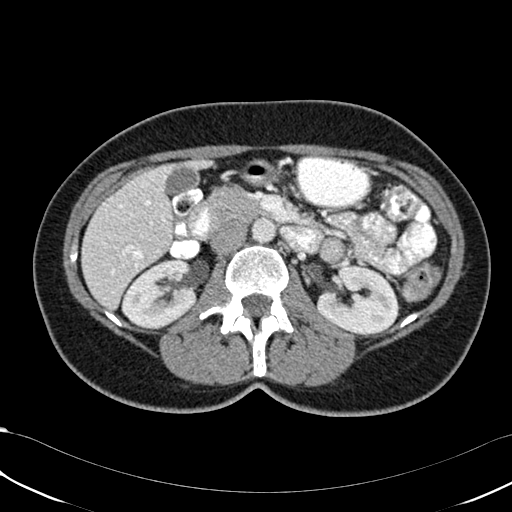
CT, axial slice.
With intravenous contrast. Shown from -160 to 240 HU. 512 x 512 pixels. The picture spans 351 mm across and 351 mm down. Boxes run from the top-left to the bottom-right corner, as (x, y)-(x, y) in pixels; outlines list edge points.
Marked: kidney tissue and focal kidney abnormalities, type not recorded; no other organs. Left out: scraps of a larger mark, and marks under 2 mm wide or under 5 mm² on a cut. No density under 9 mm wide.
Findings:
The right renal parenchyma is at (119, 259)-(196, 330), cut through its interpolar region. Left kidney tissue: (316, 263)-(400, 337), at the level of its interpolar region.
No lesion is recorded in either kidney on this cut.